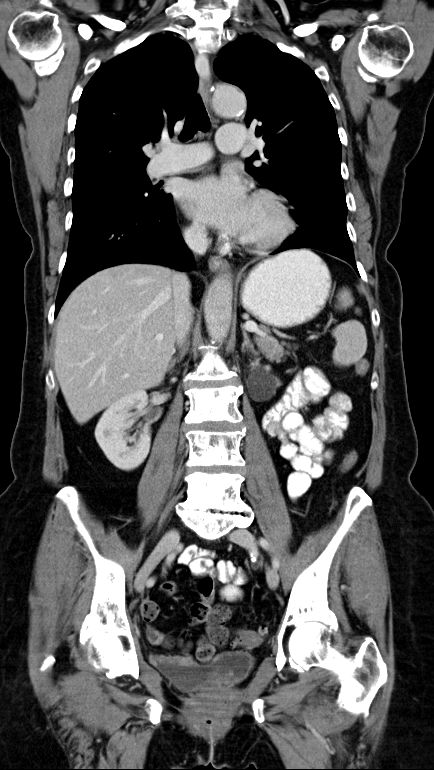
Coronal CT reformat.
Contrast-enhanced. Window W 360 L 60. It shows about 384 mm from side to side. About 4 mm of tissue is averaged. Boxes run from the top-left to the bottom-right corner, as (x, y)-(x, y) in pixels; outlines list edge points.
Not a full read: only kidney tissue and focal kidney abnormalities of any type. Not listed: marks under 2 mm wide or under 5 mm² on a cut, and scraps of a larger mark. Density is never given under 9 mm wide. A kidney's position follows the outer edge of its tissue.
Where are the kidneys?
Right kidney tissue: outline (139, 390) (146, 391) (147, 401) (142, 408) (139, 410) (134, 410) (131, 413) (131, 416) (127, 422) (127, 444) (130, 446) (133, 443) (134, 439) (137, 439) (140, 434) (147, 429) (150, 435) (150, 447) (145, 460) (137, 468) (124, 470) (115, 466) (106, 456) (97, 442) (95, 431) (99, 420) (110, 405) (120, 398). The left kidney is barely touched by this cut.
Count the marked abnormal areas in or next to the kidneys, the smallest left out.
None.
No focal abnormality is marked in the right kidney on this image.